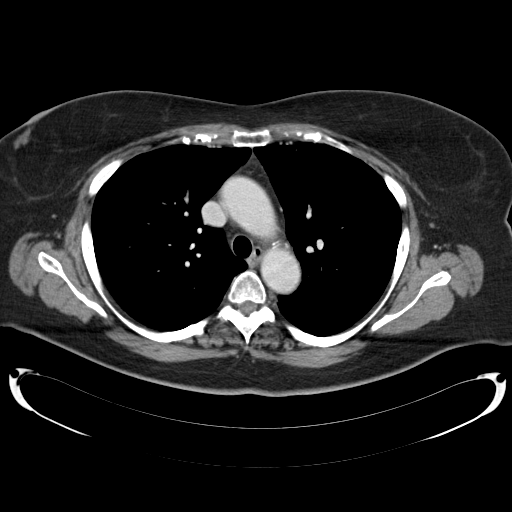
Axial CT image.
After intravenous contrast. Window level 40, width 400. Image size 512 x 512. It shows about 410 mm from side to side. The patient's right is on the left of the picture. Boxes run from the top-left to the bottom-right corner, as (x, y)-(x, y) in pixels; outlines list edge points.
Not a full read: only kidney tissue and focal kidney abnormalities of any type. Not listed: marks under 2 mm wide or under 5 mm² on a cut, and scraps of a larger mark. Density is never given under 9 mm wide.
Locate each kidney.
This slice is roughly 24 cm above the level of the kidney and shows no kidney.
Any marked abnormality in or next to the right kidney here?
No.
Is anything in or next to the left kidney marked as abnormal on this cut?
No.